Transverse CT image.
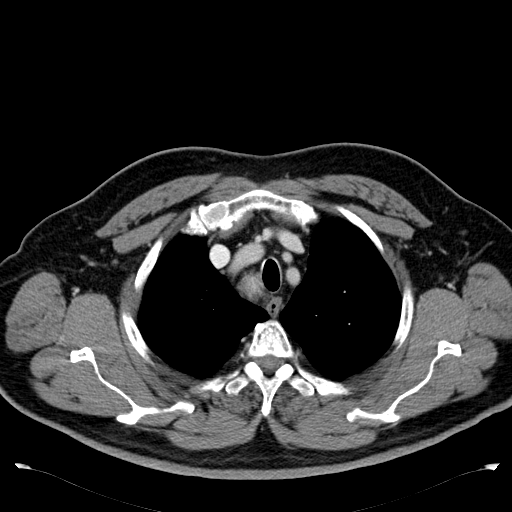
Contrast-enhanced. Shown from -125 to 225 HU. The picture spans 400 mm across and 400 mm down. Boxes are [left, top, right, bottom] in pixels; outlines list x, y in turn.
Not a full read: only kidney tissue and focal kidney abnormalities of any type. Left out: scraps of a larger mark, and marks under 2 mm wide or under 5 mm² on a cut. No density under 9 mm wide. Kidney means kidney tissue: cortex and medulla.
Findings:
The slice lies above the level of the kidneys, by about 23 cm; no kidney tissue is cut.